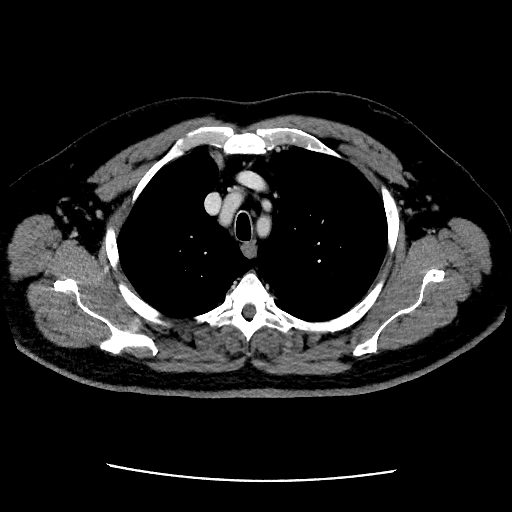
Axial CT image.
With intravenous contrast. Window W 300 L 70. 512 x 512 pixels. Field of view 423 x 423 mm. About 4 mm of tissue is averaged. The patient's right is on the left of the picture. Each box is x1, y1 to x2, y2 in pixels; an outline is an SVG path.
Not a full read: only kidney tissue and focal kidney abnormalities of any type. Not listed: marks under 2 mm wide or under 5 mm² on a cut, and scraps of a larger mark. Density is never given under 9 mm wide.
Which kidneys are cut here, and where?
This slice is roughly 22 cm above the level of the kidneys and shows no kidney.
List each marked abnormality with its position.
None.